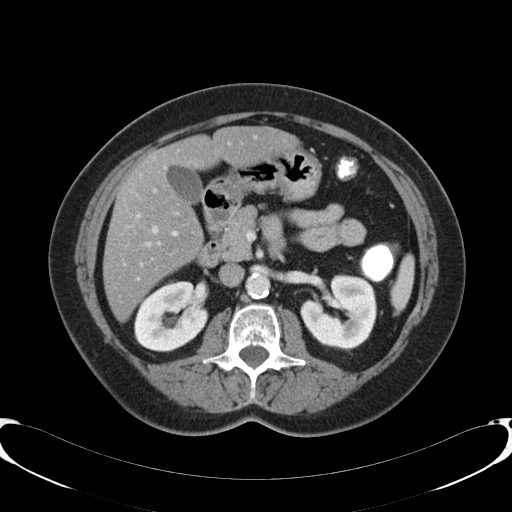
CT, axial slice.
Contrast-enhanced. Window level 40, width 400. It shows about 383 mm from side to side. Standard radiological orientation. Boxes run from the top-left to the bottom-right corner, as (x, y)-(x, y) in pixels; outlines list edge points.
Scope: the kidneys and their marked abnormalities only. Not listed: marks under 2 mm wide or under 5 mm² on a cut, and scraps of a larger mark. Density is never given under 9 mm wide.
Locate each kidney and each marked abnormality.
Right kidney tissue: outline (176, 282) (191, 282) (194, 288) (193, 297) (185, 306) (176, 306) (167, 311) (162, 316) (160, 322) (165, 326) (174, 328) (179, 325) (189, 315) (190, 309) (196, 307) (201, 310) (204, 309) (207, 312) (207, 322) (202, 330) (190, 342) (177, 349) (170, 351) (154, 351) (146, 348) (138, 342) (135, 332) (135, 319) (139, 309) (144, 301) (155, 292) (168, 284), at the level of its interpolar region. Left kidney tissue: outline (341, 275) (364, 279) (368, 282) (373, 288) (376, 302) (376, 318) (369, 337) (360, 345) (350, 349) (328, 346) (318, 340) (307, 328) (301, 316) (301, 308) (303, 305) (308, 301) (313, 301) (321, 305) (323, 309) (322, 312) (325, 315) (328, 315) (333, 318) (339, 318) (343, 322) (348, 320) (348, 311) (335, 298) (331, 288) (332, 280) (336, 276).
No focal abnormality is recorded in either kidney on this cut.